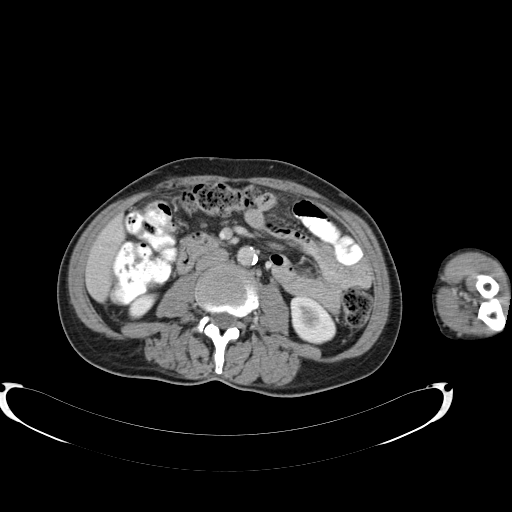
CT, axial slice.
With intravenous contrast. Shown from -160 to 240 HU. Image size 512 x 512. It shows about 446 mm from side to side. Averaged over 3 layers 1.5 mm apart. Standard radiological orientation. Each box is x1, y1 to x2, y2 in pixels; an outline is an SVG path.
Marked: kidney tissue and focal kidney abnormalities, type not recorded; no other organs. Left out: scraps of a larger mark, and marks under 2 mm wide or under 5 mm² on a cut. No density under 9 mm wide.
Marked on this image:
Right kidney tissue: outline M150 293L156 294L157 296L156 303L142 317L138 319H132L129 316V307L131 303L136 298L142 295H146Z, at the level of its lower pole. Left kidney tissue: outline M296 296L311 297L321 304L336 326V333L333 338L325 343L314 344L307 343L296 333L293 327L290 310L292 300Z; the slice crosses its lower pole.
No focal lesion is recorded in the right kidney on this cut.